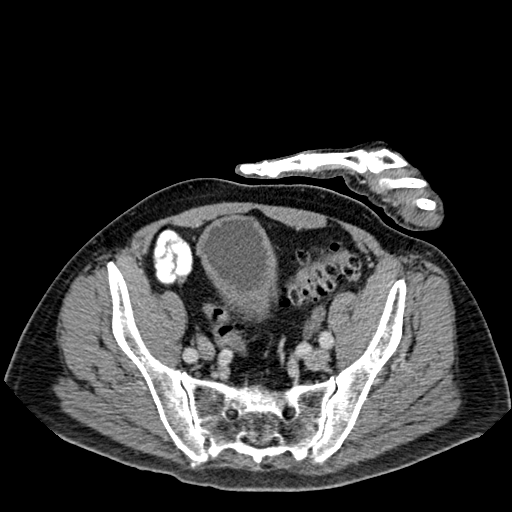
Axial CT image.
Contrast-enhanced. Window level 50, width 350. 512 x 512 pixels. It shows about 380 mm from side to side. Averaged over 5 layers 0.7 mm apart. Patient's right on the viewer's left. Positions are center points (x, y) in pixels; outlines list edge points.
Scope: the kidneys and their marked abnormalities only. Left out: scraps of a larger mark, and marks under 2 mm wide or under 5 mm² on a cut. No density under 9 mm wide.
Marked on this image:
No kidney is on this slice, which lies roughly 9 cm below the level of the kidney.